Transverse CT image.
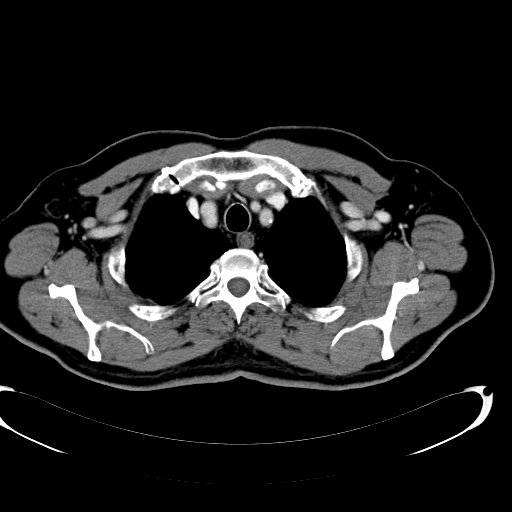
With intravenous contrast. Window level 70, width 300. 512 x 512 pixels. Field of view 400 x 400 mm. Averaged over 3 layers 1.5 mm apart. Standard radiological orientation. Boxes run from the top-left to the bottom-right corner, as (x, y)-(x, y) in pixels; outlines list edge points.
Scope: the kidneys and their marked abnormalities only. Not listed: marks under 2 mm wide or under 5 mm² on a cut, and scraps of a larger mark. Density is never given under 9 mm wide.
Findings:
No kidney is on this slice, which lies about 26 cm above the level of the kidney.